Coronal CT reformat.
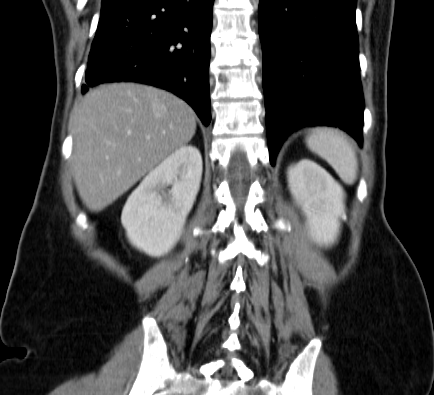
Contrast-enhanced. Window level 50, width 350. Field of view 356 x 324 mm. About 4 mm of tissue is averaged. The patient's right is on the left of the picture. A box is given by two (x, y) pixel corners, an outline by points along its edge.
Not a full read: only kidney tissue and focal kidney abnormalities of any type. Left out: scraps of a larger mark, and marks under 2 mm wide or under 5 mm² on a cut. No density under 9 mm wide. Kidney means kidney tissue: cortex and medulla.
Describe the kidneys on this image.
Right kidney tissue: (119, 143)-(204, 258). Left kidney (286, 157)-(347, 248).
No focal abnormality is marked in either kidney on this image.